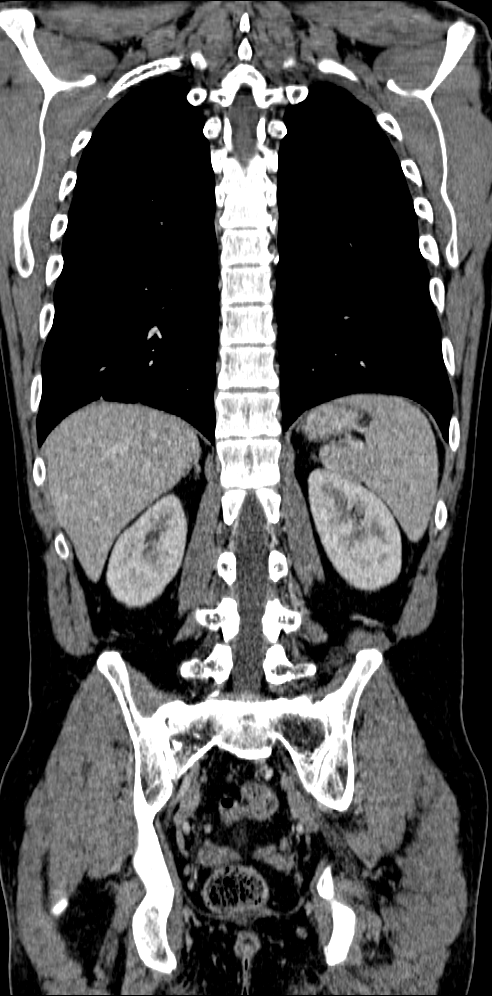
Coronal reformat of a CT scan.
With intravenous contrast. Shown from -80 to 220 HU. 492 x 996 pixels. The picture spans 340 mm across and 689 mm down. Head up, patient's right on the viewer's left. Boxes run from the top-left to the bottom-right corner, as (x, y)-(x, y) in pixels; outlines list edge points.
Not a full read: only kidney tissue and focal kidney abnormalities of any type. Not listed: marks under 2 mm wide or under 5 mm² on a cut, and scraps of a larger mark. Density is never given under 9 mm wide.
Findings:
The right renal parenchyma is at (106, 493)-(188, 609). Left kidney tissue: (307, 467)-(404, 592).
No focal abnormality is marked in either kidney on this image.